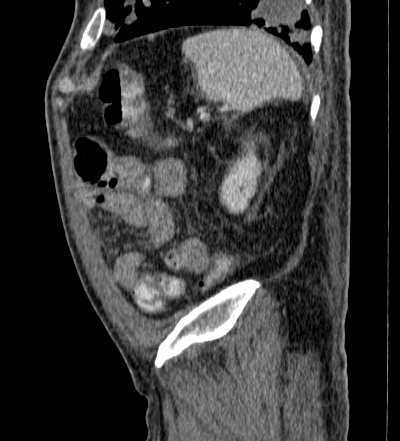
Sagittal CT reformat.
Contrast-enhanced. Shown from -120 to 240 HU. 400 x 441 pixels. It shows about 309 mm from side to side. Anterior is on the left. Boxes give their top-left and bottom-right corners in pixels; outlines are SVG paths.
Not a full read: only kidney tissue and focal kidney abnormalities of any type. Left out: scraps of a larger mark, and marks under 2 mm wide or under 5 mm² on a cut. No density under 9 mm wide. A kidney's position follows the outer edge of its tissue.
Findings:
Left kidney x1=216 y1=140 x2=264 y2=218.